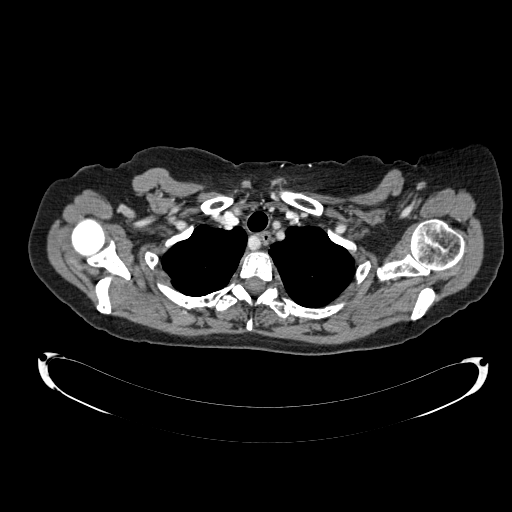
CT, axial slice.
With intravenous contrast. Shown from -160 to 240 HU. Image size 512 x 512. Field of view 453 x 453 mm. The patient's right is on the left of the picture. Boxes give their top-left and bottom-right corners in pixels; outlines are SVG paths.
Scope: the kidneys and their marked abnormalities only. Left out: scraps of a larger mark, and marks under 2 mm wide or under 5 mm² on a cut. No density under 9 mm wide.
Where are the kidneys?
This slice is roughly 24 cm above the level of the kidneys and shows no kidney.
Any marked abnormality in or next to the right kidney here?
No.
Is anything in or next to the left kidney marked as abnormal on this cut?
No.